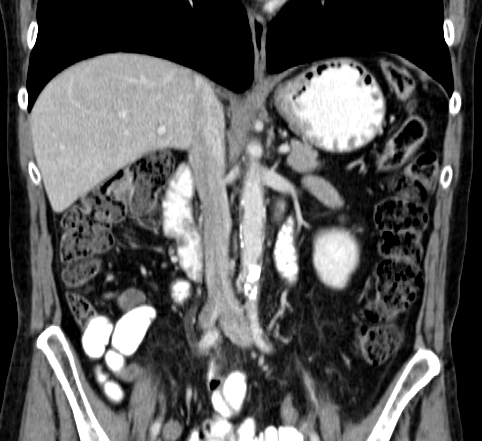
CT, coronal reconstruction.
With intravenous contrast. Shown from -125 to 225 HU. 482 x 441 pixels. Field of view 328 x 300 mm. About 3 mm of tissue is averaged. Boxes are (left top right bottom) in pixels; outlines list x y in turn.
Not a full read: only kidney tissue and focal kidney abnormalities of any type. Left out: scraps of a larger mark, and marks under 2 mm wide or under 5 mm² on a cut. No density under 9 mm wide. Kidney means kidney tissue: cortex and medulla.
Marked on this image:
No right kidney on this image. Left kidney tissue: (310 230 360 289).
The left kidney shows no marked lesion here.